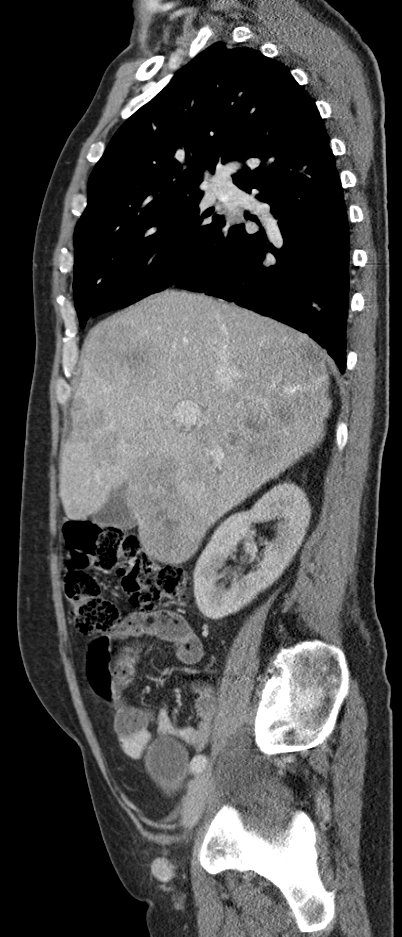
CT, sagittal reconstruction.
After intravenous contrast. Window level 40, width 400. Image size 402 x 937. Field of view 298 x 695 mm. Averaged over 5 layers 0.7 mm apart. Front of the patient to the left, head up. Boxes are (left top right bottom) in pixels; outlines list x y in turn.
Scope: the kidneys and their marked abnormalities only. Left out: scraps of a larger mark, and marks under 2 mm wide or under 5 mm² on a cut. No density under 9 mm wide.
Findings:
Right kidney tissue: outline (283 482 294 482 298 484 306 493 307 502 310 508 310 516 307 529 297 552 280 577 267 586 253 600 240 610 228 614 220 619 212 619 206 616 200 609 195 597 194 573 200 557 204 553 210 541 217 533 217 529 230 518 249 511 267 493).
No focal abnormality is marked in the right kidney on this image.